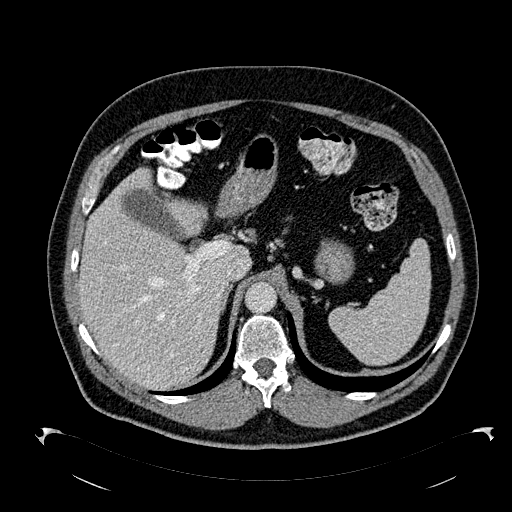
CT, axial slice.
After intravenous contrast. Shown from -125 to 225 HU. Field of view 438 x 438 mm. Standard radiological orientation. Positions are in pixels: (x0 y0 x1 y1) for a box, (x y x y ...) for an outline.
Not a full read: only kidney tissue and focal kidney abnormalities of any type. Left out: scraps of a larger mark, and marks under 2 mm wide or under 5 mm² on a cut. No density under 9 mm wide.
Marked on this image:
This slice is less than 3 cm above the level of the kidneys and shows no kidney.